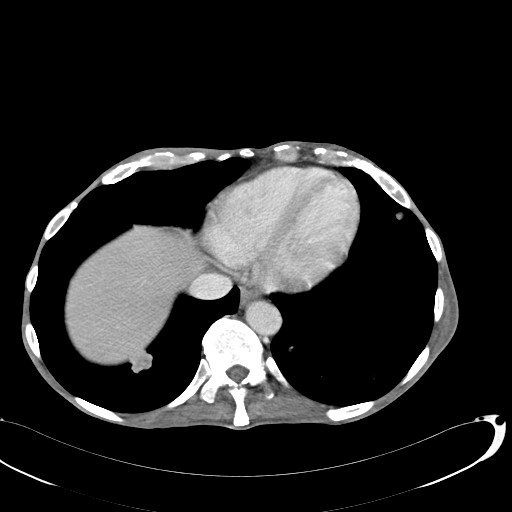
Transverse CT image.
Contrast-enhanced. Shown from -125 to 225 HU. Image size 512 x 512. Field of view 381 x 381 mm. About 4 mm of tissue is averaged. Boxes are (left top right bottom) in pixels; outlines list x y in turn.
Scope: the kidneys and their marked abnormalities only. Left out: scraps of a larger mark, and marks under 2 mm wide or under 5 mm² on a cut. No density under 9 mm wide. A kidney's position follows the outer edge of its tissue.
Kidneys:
The slice lies above the level of the kidney, by roughly 10 cm; no kidney tissue is cut.